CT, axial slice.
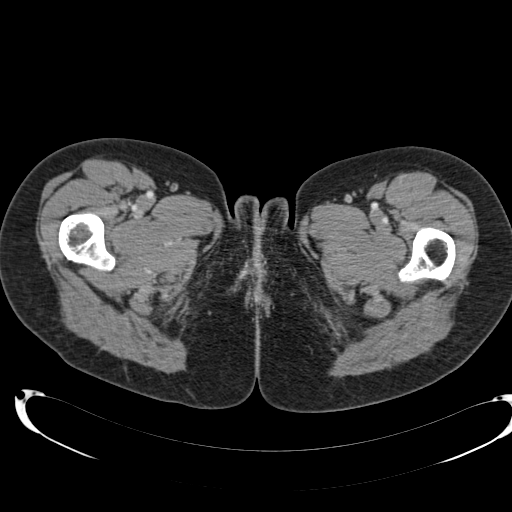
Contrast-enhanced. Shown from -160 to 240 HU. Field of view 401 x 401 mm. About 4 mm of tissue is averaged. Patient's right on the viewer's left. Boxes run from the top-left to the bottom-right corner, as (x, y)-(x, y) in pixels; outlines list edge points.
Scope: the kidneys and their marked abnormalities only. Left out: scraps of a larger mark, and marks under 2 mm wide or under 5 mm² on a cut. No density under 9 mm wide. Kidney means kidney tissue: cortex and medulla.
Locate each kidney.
This slice is roughly 21 cm below the level of the kidneys and shows no kidney.
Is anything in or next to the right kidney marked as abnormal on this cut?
No.
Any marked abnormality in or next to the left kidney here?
No.